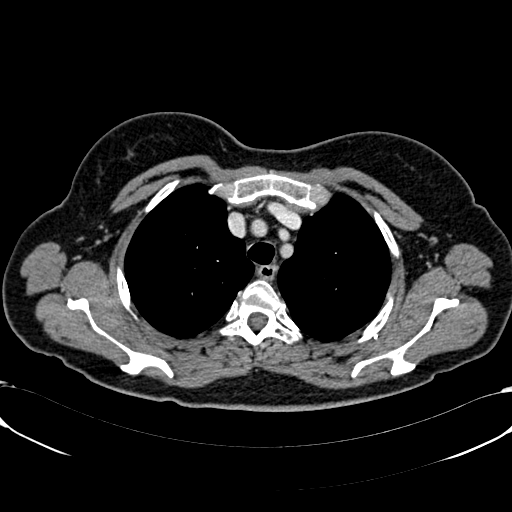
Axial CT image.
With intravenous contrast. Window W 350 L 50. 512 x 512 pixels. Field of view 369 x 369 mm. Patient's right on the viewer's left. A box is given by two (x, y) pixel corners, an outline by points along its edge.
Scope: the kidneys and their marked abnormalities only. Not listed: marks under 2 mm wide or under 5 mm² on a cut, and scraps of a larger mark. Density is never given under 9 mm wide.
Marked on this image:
The slice lies above the level of the kidneys, by roughly 20 cm; no kidney tissue is cut.